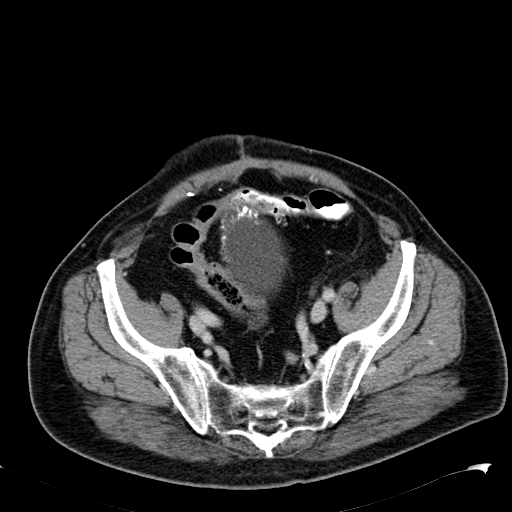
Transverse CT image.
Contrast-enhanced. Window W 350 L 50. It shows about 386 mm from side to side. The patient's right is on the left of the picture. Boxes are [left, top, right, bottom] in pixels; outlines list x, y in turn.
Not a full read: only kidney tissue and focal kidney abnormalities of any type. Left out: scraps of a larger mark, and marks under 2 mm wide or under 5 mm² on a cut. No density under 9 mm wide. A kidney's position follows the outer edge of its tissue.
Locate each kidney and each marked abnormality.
This slice is about 7 cm below the level of the kidney and shows no kidney.